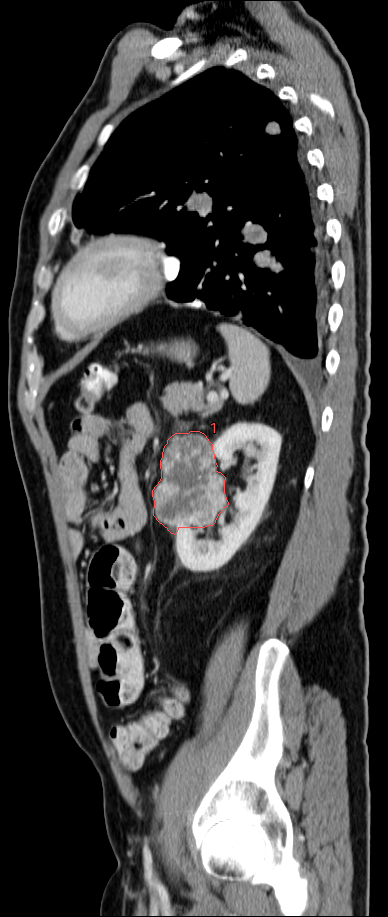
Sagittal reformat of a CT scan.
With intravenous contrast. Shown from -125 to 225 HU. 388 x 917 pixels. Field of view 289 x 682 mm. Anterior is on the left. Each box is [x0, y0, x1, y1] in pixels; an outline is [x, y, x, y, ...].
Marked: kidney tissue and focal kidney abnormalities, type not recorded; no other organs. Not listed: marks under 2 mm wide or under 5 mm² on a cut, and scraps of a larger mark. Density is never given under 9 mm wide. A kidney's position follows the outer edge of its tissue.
Left kidney tissue: outline [240, 421, 249, 421, 267, 425, 272, 427, 281, 436, 282, 445, 272, 493, 271, 496, 267, 499, 256, 528, 241, 545, 234, 556, 214, 572, 193, 572, 185, 566, 178, 556, 176, 544, 177, 527, 193, 526, 198, 530, 201, 530, 202, 532, 199, 539, 201, 542, 210, 542, 212, 540, 219, 540, 220, 538, 217, 531, 223, 526, 229, 524, 238, 511, 237, 493, 241, 490, 246, 490, 248, 488, 247, 483, 250, 476, 256, 471, 254, 469, 255, 460, 252, 450, 235, 450, 232, 458, 233, 461, 231, 462, 225, 462, 223, 460, 217, 460, 214, 462, 213, 455, 210, 451, 211, 446, 215, 444, 215, 442, 223, 433].
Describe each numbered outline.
1. 7.6 x 5.5 cm focal abnormality of the left kidney, anterior part, attenuation near 70 HU, hypodense to the adjacent parenchyma (150 HU).